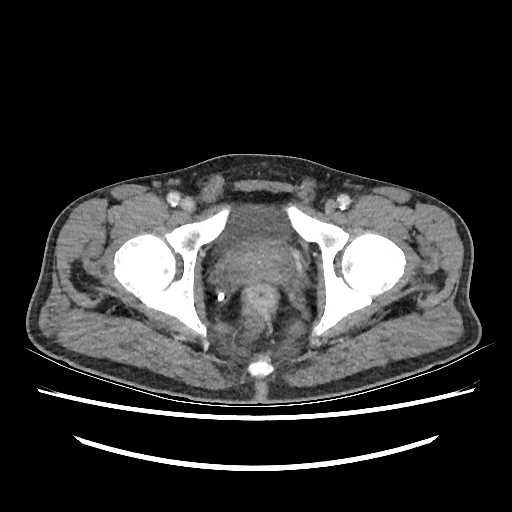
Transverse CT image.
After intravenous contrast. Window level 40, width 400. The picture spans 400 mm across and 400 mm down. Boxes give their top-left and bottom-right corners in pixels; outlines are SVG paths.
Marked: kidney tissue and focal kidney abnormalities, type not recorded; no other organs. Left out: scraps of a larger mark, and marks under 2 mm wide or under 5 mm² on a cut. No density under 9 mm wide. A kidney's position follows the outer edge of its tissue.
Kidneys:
This slice is about 17 cm below the level of the kidneys and shows no kidney.